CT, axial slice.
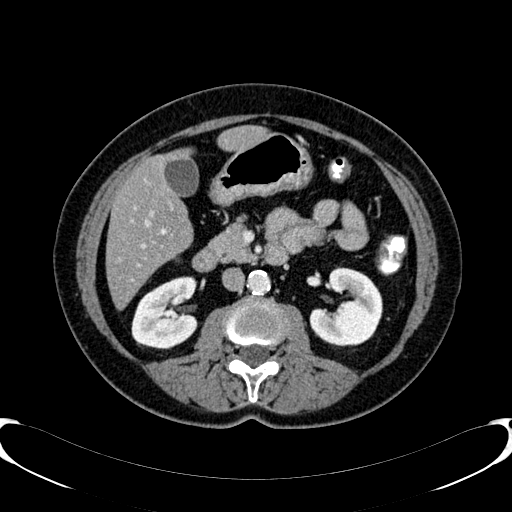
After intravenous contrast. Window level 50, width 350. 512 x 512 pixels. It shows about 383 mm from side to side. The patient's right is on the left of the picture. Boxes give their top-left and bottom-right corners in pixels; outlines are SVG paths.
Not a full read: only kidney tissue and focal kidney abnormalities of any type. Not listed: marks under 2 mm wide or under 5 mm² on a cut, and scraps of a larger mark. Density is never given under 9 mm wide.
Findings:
Right kidney tissue: outline M181 277L194 279L196 281V288L191 298H172L165 307L164 317L167 320L171 321L182 315L192 316L195 318L197 325L194 333L186 340L169 348L152 347L136 340L132 335V324L138 304L142 298L156 287Z, at the level of its interpolar region. Left kidney tissue: outline M337 268H349L362 273L373 282L381 296L382 313L377 327L374 333L367 340L358 344L338 345L326 342L316 334L310 324V317L313 310L322 309L331 316L338 315L339 314L337 313L342 303L349 302L353 299L350 292L347 289L338 292L332 288L330 283V275L331 272Z, cut through its interpolar region.
No focal abnormality is marked in either kidney on this image.